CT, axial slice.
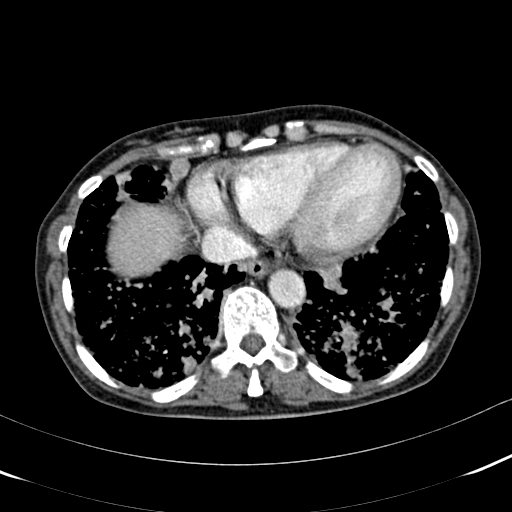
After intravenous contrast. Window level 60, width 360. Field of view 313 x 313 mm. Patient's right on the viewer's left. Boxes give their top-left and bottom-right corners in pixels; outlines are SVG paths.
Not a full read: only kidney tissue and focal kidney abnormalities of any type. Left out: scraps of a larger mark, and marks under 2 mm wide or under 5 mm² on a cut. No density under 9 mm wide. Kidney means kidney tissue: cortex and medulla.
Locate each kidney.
The slice lies above the level of the kidneys, by about 4 cm; no kidney tissue is cut.
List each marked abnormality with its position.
None.